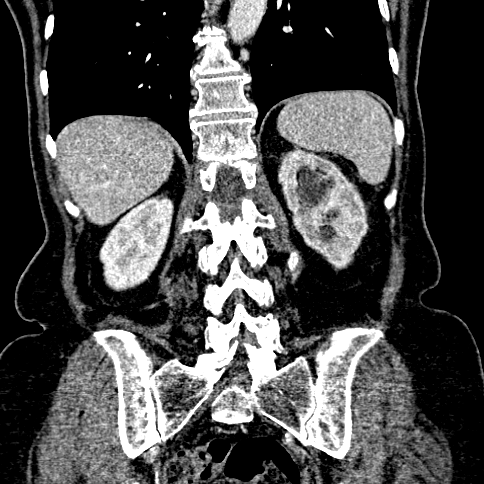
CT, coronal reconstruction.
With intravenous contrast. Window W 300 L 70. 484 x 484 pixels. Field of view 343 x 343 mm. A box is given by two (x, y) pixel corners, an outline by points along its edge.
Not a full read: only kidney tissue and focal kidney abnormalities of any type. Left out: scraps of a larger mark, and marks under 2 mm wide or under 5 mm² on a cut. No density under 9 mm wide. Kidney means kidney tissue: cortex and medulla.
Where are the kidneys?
Right kidney (98, 194)-(176, 293). Left kidney (277, 149)-(370, 270).
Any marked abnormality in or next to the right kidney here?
Yes. Right renal focal lesion, at (157, 196)-(163, 201); under 5 mm on this cut.
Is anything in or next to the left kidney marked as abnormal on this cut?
No. No focal abnormality is marked in the left kidney on this image.